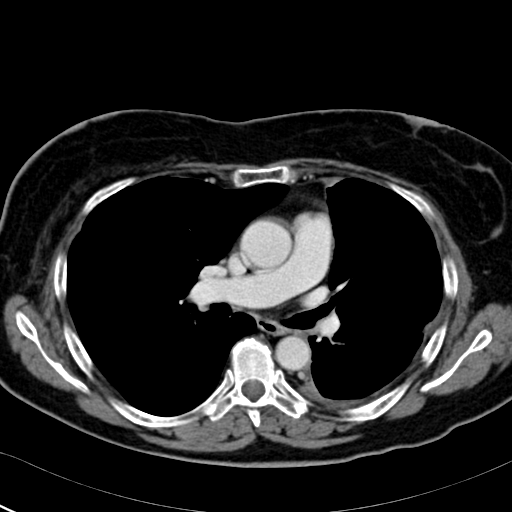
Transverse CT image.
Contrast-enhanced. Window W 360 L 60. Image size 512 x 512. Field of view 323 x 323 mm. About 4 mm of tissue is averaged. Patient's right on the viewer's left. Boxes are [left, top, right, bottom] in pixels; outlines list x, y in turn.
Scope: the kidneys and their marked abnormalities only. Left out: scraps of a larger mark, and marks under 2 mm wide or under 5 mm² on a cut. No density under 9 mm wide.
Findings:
The slice lies above the level of the kidneys, by about 15 cm; no kidney tissue is cut.